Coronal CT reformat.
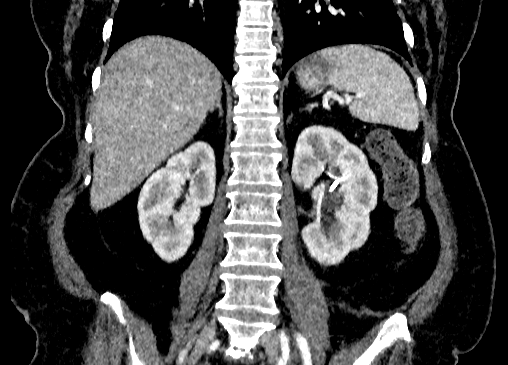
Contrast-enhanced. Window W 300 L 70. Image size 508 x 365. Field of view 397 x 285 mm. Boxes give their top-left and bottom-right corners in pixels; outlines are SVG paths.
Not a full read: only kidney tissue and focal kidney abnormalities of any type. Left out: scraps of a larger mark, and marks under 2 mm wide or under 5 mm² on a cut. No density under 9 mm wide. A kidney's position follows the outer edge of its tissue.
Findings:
Right kidney tissue: outline M198 141H204L210 145L214 153V198L210 204L203 207L200 210V216L192 227V238L186 253L179 259L173 262H168L157 254L152 245L147 242L143 236L141 226L139 224L138 198L146 181L159 168L162 167L170 157L178 152L185 150L194 142Z. Left kidney tissue: outline M312 125L332 127L335 130L339 131L350 142L360 148L364 153L371 170L376 177V182L378 184V197L375 208L370 214L369 236L361 247L354 249L342 262L338 264L324 265L317 262L308 251L306 244L302 238V232L304 228L307 224L313 221L317 215H322L321 220L326 227H330L335 222V213L339 206L346 199V195L342 191V187L345 184L344 181L346 177L337 164L332 161L325 164L319 177L315 180L308 181L306 183H298L294 180L292 175V162L297 140L301 132L306 127Z.
No focal abnormality is recorded in either kidney on this cut.